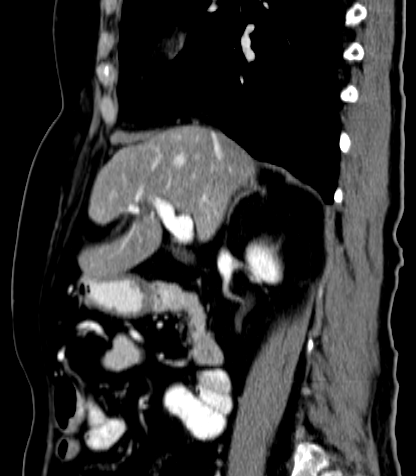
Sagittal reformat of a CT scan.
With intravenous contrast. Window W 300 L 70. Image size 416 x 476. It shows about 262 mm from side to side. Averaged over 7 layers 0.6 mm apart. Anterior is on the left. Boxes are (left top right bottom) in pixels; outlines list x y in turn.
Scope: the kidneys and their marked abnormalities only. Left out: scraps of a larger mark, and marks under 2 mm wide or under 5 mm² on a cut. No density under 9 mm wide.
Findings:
The right renal parenchyma is at (245 244 281 285).
No focal lesion is recorded in the right kidney on this cut.